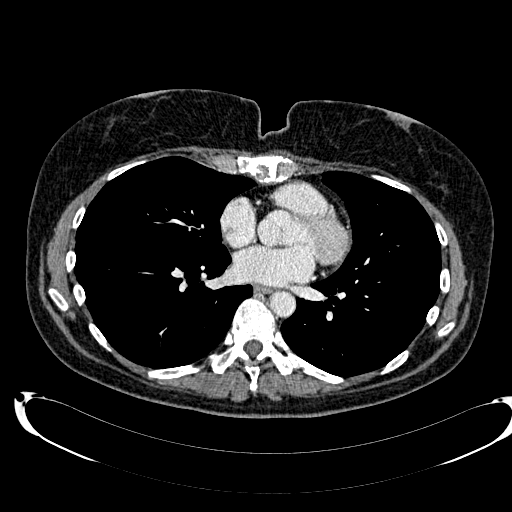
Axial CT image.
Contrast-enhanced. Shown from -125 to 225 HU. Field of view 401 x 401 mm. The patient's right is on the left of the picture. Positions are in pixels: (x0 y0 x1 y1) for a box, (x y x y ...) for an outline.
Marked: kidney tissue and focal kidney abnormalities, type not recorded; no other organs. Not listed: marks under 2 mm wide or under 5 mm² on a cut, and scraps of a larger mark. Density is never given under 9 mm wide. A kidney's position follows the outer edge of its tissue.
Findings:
This slice is about 12 cm above the level of the kidneys and shows no kidney.